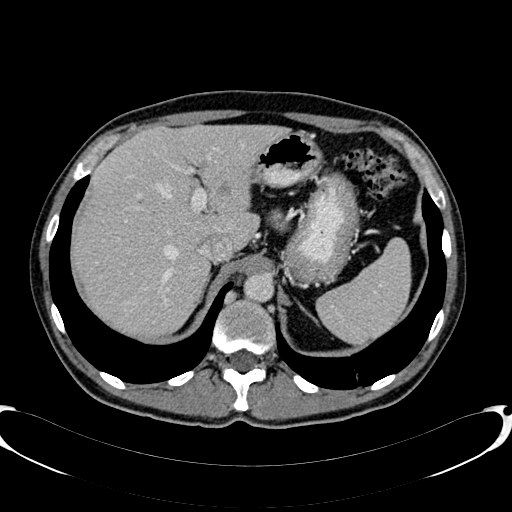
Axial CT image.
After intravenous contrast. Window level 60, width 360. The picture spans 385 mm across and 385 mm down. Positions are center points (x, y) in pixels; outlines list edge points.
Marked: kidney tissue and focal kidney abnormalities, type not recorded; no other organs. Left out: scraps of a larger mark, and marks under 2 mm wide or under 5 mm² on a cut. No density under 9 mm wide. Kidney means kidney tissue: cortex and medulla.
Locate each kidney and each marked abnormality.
The slice lies above the level of the kidneys, by less than 3 cm; no kidney tissue is cut.